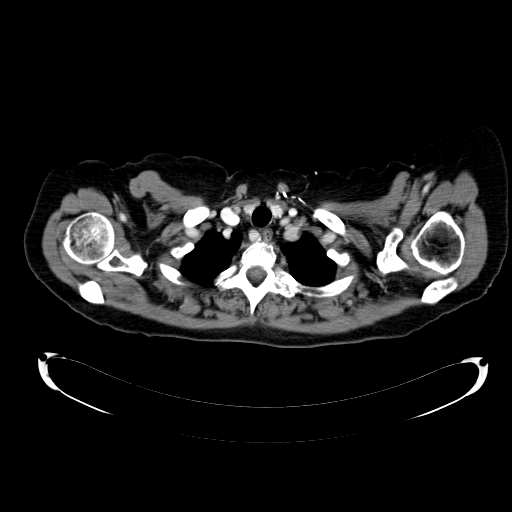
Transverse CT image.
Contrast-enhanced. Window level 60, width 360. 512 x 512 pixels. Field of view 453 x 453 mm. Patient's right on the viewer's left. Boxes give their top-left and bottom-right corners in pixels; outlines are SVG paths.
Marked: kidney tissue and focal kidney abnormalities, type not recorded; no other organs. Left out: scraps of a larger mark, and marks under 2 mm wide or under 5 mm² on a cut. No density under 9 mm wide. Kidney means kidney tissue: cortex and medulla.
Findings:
No kidney is on this slice, which lies about 26 cm above the level of the kidneys.